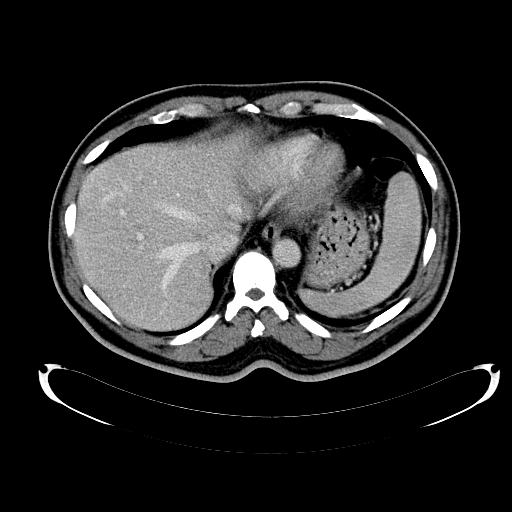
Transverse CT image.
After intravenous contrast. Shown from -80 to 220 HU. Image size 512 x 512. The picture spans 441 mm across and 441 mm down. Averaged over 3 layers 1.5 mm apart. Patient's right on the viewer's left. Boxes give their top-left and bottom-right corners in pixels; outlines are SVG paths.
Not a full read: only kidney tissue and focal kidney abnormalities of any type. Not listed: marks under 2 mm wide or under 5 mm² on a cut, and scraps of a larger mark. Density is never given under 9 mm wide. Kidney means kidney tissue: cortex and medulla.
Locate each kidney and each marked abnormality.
This slice is about 4 cm above the level of the kidneys and shows no kidney.